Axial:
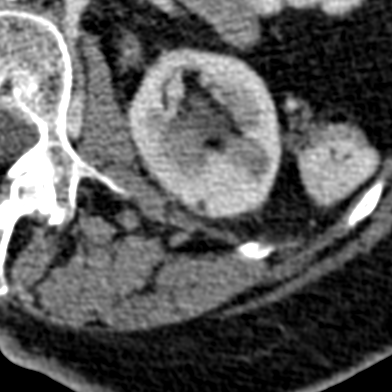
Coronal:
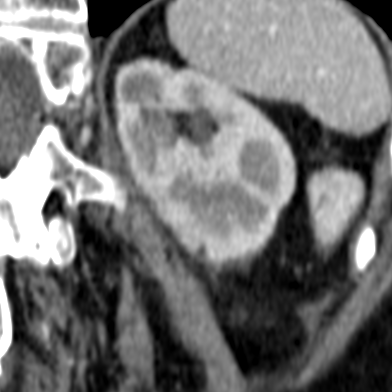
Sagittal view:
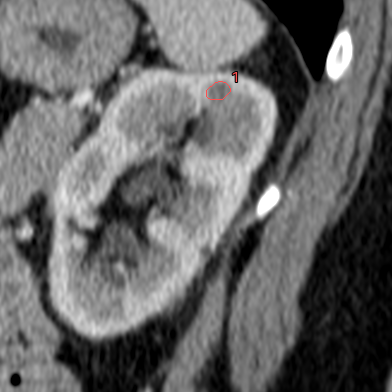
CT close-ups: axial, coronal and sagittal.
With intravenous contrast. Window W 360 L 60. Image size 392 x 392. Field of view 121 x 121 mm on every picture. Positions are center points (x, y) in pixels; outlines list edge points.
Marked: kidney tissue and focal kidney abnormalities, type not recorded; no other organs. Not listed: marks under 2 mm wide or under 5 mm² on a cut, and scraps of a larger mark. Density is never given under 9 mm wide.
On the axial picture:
Left kidney tissue: outline (170, 50) (212, 52) (231, 59) (238, 59) (244, 62) (254, 72) (256, 79) (266, 89) (266, 94) (273, 103) (275, 120) (280, 132) (280, 171) (276, 173) (273, 179) (273, 186) (268, 196) (258, 208) (239, 213) (208, 213) (208, 207) (202, 199) (200, 199) (196, 204) (188, 201) (177, 191) (171, 189) (159, 177) (156, 177) (144, 162) (138, 144) (131, 136) (129, 106) (132, 100) (141, 93) (141, 84) (144, 76) (153, 67) (157, 66) (160, 60).
Left renal lesion, at center (202, 206); under 5 mm on this cut.
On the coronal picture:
Left kidney tissue: outline (141, 60) (157, 60) (174, 69) (200, 70) (218, 83) (225, 84) (233, 89) (284, 136) (295, 159) (297, 184) (292, 198) (286, 199) (283, 202) (263, 246) (255, 253) (237, 259) (208, 259) (206, 256) (206, 247) (202, 244) (196, 249) (192, 248) (175, 227) (159, 212) (147, 195) (141, 181) (130, 164) (126, 151) (122, 128) (118, 119) (115, 90) (115, 80) (119, 72) (124, 67) (134, 65).
Lesion of the left kidney, at center (194, 92); seen only at its margin on this cut. Lesion of the left kidney, at center (201, 251); under 5 mm on this cut.
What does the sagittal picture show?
Left kidney tissue: outline (157, 69) (166, 69) (178, 74) (230, 73) (246, 75) (255, 83) (262, 85) (275, 98) (278, 109) (275, 135) (263, 153) (245, 194) (218, 245) (214, 248) (207, 244) (201, 249) (200, 252) (203, 262) (194, 271) (186, 286) (174, 293) (138, 325) (109, 340) (93, 340) (72, 325) (66, 319) (61, 308) (51, 299) (48, 278) (50, 254) (54, 243) (53, 199) (57, 187) (61, 183) (64, 167) (98, 129) (112, 100) (141, 75) (149, 74).
1. The left kidney has a lesion of 7 x 5 mm, posterior upper third.
Marked but not outlined on the picture:
Left renal lesion, at center (206, 251); under 5 mm on this cut.
Axial center (202, 206), coronal center (201, 251) and sagittal center (206, 251) show the same lesion: left kidney, posterior middle third, under 5 mm on the axial cut.